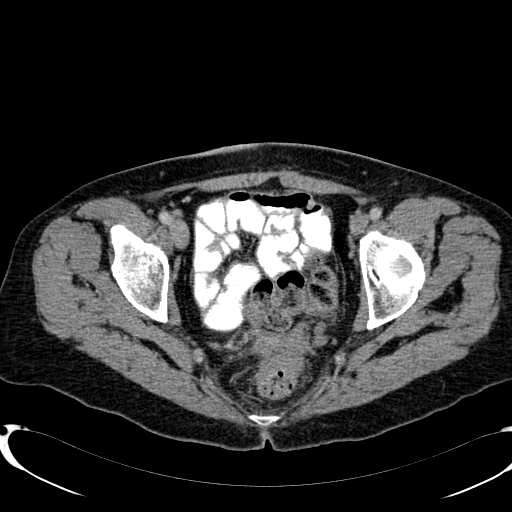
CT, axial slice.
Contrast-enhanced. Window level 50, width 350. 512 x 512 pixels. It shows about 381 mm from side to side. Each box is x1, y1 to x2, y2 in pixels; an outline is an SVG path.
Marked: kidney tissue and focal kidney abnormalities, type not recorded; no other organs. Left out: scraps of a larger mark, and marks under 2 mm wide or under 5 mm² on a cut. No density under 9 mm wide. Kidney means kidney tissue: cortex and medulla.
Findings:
No kidney is on this slice, which lies about 13 cm below the level of the kidneys.